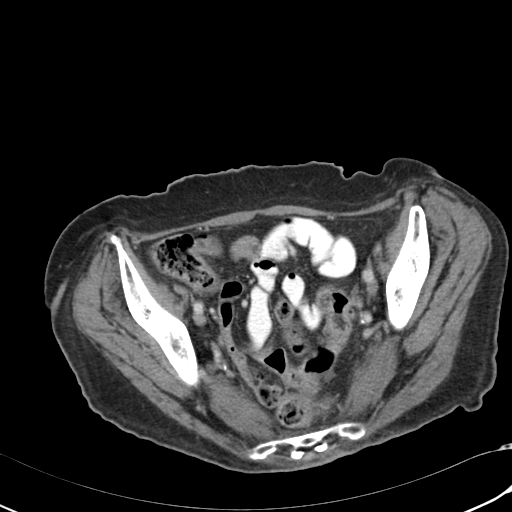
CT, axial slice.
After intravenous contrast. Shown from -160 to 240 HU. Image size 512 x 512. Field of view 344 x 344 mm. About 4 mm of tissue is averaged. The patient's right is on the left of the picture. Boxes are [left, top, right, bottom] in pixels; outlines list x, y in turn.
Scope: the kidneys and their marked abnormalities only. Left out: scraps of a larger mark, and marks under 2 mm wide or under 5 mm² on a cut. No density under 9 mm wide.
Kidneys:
No kidney is on this slice, which lies roughly 11 cm below the level of the kidneys.